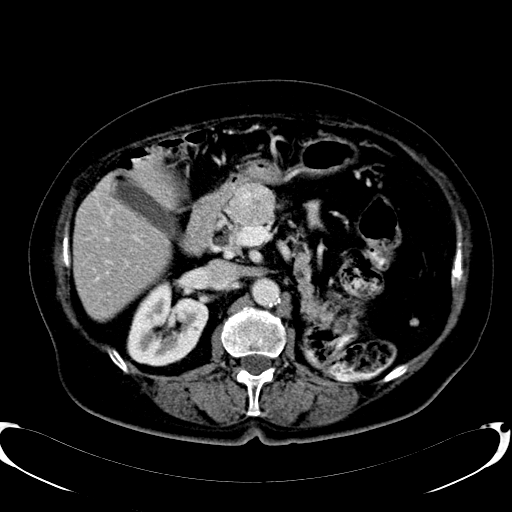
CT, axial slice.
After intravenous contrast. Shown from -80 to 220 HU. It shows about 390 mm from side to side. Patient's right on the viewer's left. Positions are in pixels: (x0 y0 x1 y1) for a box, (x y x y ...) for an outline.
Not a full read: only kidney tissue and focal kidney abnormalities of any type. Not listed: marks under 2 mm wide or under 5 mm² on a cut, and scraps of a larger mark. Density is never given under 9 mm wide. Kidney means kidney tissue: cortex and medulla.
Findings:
Right kidney tissue: outline (164 282 168 282 171 286 171 306 167 322 154 329 154 330 159 335 164 339 165 337 171 336 173 333 179 332 181 330 182 324 178 320 176 322 175 315 177 311 177 304 182 299 193 299 194 301 203 302 203 304 206 306 209 312 208 320 205 327 202 329 201 335 198 338 197 343 192 351 187 353 180 360 165 365 139 364 131 358 129 352 127 351 127 341 129 340 131 324 133 323 135 312 139 308 140 303 143 301 143 299 156 286 163 284). The left kidney is absent.
- Right renal lesion, at (193 326 199 332); under 5 mm on this cut.